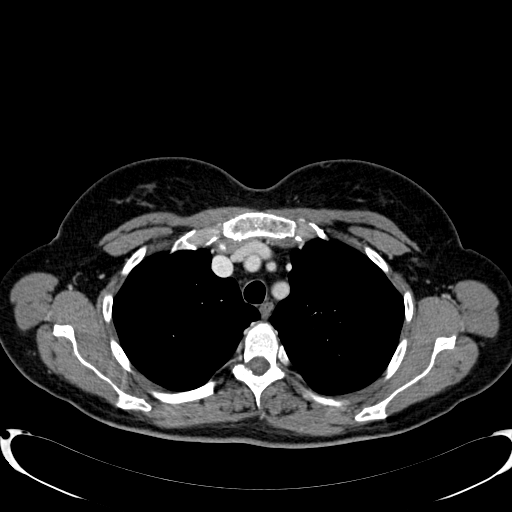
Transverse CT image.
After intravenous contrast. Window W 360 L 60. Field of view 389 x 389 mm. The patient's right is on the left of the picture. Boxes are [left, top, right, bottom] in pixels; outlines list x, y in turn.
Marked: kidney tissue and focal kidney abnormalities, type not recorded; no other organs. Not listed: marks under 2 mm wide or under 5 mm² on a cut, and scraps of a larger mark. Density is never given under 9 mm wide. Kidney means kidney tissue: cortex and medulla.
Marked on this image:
The slice lies above the level of the kidneys, by roughly 20 cm; no kidney tissue is cut.